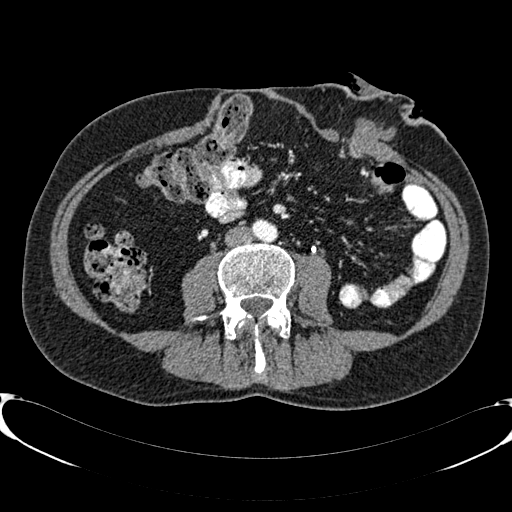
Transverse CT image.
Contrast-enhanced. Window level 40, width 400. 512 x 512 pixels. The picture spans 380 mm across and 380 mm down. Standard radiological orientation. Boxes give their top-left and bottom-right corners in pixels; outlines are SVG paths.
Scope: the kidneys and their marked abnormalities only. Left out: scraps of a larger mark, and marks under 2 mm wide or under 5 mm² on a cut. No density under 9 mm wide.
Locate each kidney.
This slice is less than 3 cm below the level of the kidneys and shows no kidney.
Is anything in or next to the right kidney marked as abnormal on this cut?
No.
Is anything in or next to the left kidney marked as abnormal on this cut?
No.